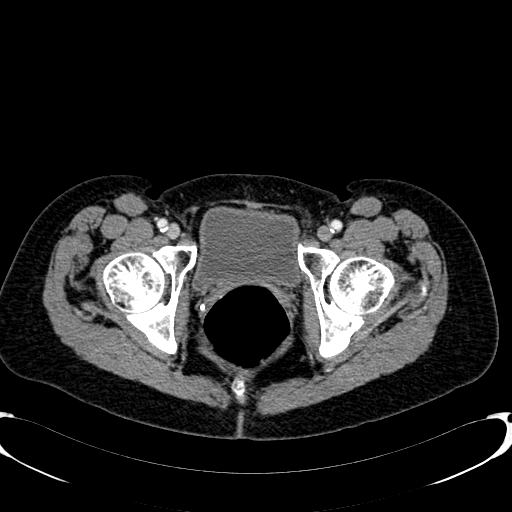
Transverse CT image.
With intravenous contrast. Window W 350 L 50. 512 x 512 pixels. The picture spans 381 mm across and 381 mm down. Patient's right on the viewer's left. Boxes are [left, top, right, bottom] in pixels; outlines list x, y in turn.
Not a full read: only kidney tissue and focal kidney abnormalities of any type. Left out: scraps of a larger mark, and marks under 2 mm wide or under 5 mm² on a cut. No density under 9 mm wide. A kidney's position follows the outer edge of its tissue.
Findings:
The slice lies below the level of the kidneys, by roughly 18 cm; no kidney tissue is cut.